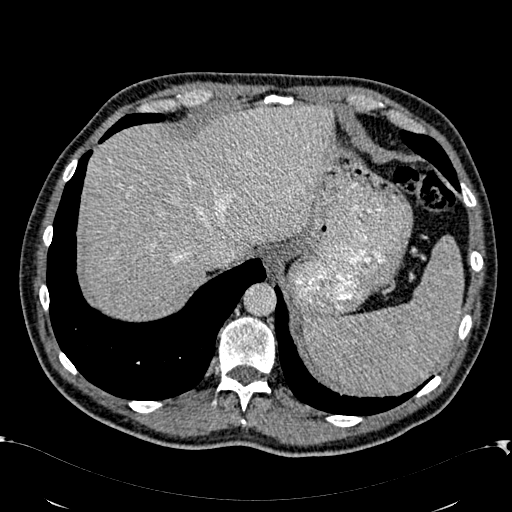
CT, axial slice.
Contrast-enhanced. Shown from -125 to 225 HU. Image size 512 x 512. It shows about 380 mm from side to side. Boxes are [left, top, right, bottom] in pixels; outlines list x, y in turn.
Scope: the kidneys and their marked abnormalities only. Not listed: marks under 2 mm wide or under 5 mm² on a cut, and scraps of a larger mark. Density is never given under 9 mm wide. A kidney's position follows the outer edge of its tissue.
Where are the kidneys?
This slice is less than 3 cm above the level of the kidneys and shows no kidney.
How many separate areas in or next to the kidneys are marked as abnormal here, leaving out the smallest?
None.